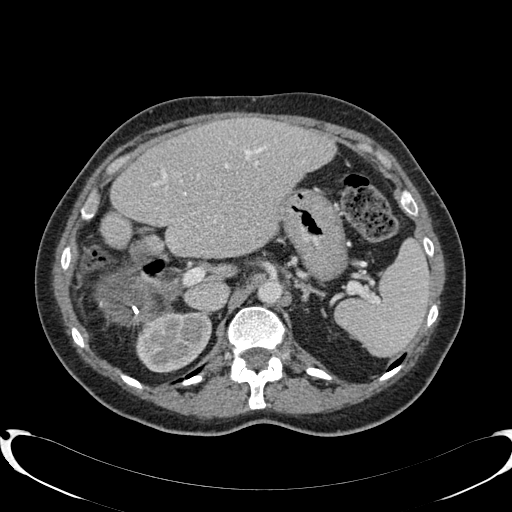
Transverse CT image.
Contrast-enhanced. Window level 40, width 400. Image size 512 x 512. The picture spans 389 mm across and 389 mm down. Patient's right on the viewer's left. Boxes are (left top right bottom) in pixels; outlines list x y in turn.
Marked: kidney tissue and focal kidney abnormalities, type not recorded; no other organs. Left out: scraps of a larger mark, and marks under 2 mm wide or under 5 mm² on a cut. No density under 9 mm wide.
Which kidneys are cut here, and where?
Right kidney (135 311 214 375), cut through its upper third. This cut lies at the very end of the left kidney.
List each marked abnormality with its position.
No focal abnormality is marked in the right kidney on this image.